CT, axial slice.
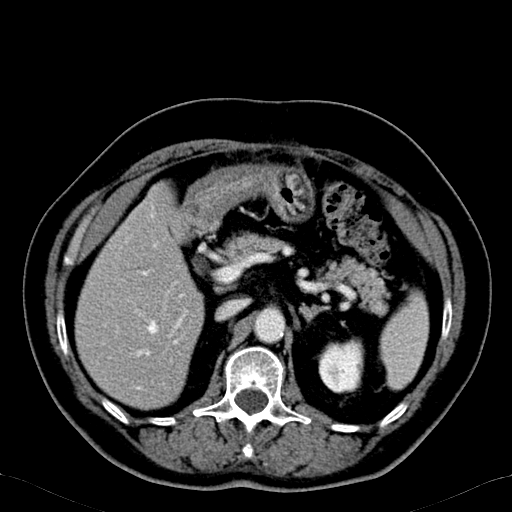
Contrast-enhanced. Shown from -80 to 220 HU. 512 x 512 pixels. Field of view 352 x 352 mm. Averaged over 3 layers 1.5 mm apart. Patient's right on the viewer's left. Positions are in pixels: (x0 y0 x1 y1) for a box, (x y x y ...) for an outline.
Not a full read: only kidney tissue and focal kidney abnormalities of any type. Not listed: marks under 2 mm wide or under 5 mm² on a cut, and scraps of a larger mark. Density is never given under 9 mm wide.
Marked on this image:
No right kidney on this image. The left renal parenchyma is at (316 338 365 395); the slice crosses its upper pole.
- Left renal lesion, at (356 363 362 371); smaller than 5 mm in this plane.